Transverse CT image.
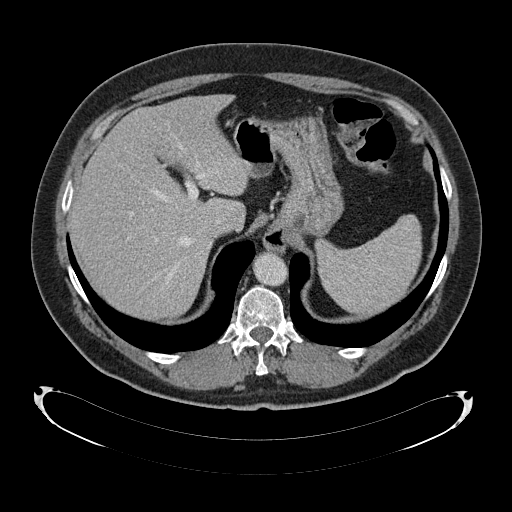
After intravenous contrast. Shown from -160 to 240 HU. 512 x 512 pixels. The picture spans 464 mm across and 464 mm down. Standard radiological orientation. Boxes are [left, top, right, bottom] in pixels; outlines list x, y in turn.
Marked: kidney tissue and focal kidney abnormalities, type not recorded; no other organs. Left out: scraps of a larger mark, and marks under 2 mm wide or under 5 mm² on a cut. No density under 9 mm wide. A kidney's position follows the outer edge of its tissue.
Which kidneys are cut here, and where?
No kidney is on this slice, which lies roughly 3 cm above the level of the kidneys.
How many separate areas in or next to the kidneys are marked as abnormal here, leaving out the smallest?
None.